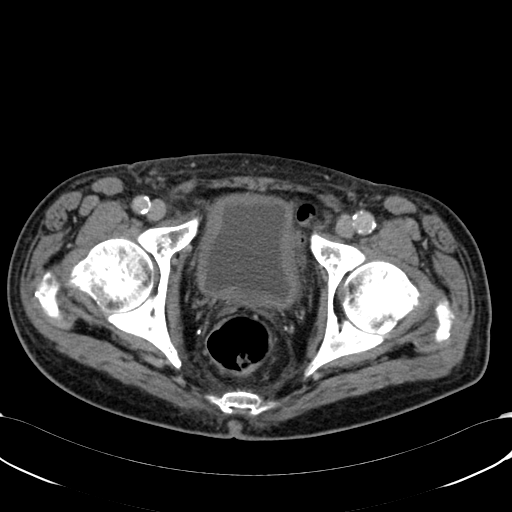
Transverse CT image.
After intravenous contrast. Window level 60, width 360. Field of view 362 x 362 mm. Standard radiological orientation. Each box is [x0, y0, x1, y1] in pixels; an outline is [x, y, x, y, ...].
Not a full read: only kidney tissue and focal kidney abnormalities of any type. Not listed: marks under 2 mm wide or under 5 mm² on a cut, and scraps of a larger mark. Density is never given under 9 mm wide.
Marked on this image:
This slice is about 16 cm below the level of the kidneys and shows no kidney.